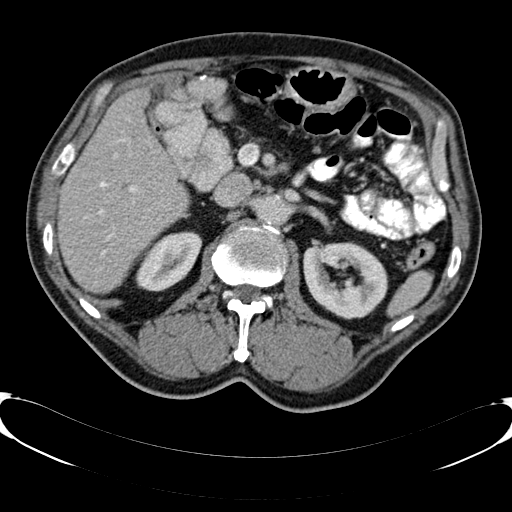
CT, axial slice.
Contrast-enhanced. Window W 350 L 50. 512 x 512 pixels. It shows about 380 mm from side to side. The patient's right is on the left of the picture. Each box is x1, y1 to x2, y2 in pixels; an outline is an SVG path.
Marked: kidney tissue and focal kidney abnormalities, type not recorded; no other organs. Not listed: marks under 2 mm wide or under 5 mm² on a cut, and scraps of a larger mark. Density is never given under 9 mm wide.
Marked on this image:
Right kidney x1=135 y1=230 x2=204 y2=293, at the level of its upper pole. The left renal parenchyma is at x1=302 y1=241 x2=389 y2=321.
No abnormality is recorded in either kidney on this cut.